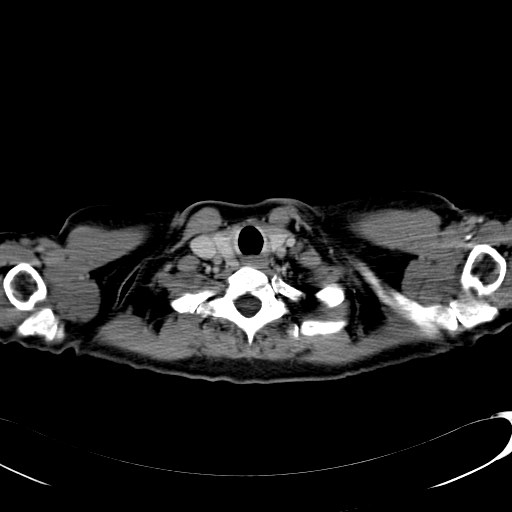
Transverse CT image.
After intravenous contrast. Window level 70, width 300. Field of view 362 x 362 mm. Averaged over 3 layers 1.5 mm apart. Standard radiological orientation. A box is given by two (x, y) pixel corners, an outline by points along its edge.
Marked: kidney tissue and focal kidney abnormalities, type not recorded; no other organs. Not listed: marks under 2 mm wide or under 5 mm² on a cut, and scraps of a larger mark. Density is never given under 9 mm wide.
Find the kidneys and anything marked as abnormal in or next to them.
No kidney is on this slice, which lies roughly 22 cm above the level of the kidneys.